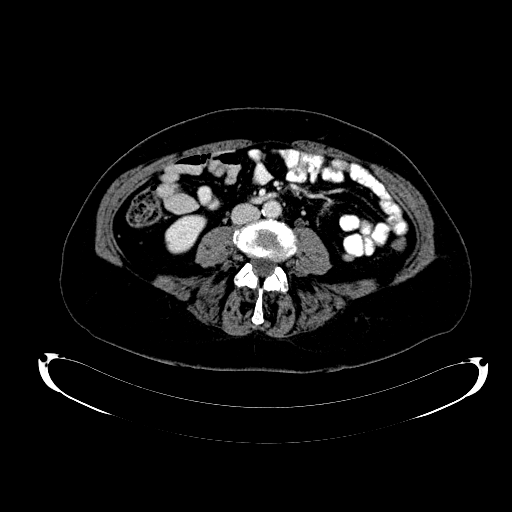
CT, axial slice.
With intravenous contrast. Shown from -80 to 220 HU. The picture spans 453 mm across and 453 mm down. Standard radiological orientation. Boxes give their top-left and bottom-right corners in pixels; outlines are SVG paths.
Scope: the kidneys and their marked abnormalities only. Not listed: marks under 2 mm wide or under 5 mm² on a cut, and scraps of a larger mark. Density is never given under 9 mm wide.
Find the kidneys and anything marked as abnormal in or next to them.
Right kidney x1=164 y1=214 x2=208 y2=255, at the level of its lower pole. No left kidney on this image.
The right kidney shows no marked focal lesion here.